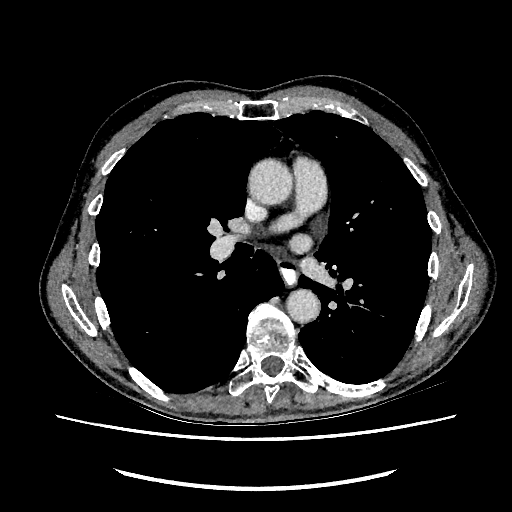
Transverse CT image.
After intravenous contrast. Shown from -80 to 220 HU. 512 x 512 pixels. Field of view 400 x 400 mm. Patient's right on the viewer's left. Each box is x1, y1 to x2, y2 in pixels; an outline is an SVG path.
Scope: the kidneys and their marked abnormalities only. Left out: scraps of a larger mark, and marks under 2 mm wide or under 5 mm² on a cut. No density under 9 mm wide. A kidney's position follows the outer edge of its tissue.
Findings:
The slice lies above the level of the kidneys, by about 13 cm; no kidney tissue is cut.